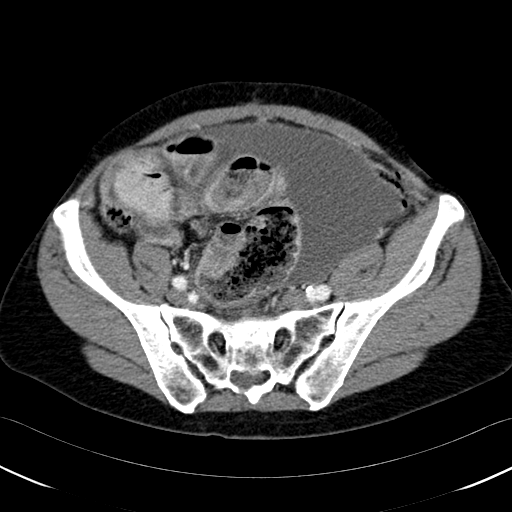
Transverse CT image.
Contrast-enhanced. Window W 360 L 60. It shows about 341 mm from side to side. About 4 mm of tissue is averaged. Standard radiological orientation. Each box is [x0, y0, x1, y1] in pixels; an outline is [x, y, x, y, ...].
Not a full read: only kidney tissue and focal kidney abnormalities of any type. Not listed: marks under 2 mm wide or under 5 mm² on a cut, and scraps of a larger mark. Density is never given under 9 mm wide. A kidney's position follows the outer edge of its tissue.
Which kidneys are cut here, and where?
The slice lies below the level of the kidneys, by roughly 10 cm; no kidney tissue is cut.
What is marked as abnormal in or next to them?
None.